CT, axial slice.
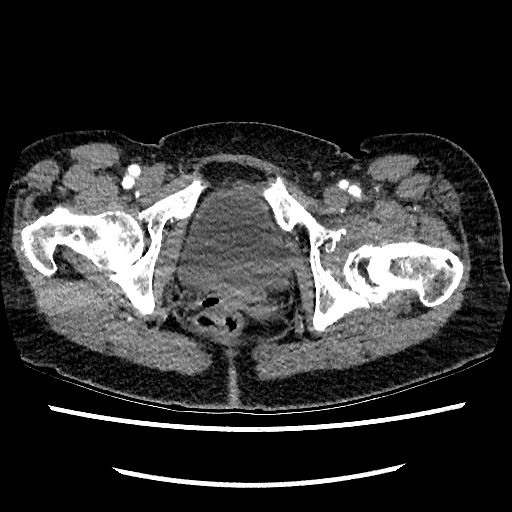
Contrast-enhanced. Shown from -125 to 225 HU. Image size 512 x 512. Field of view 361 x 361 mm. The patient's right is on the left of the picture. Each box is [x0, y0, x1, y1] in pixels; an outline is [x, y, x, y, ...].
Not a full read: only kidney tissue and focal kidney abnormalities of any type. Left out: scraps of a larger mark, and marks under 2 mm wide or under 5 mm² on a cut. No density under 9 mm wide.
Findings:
This slice is about 15 cm below the level of the kidneys and shows no kidney.